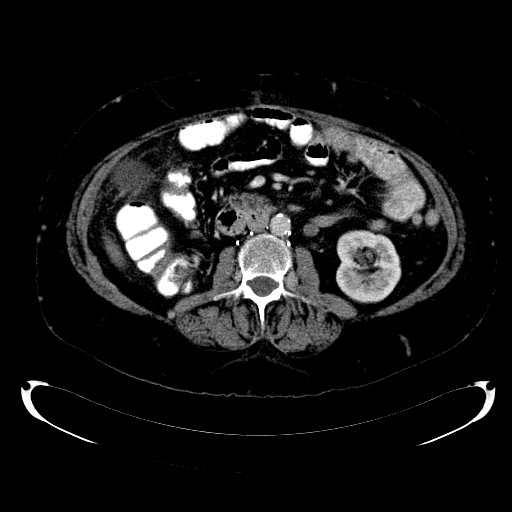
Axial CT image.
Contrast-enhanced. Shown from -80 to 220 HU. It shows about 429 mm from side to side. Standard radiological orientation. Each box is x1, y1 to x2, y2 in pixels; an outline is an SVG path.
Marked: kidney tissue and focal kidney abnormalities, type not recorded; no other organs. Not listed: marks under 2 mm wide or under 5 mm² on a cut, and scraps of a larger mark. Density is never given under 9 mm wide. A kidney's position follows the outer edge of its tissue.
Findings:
The right renal fossa holds no kidney. Left kidney tissue: x1=334 y1=228 x2=403 y2=305, cut through its lower third.